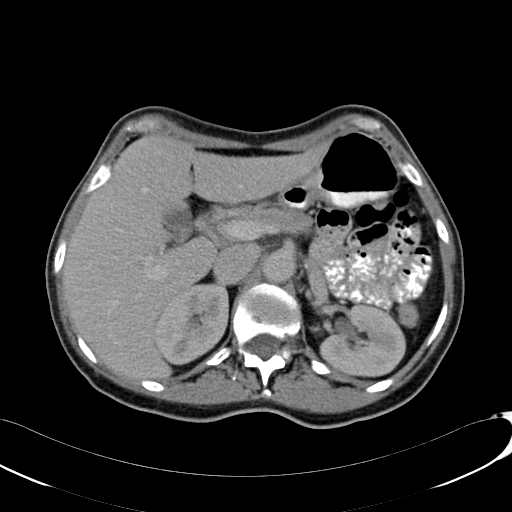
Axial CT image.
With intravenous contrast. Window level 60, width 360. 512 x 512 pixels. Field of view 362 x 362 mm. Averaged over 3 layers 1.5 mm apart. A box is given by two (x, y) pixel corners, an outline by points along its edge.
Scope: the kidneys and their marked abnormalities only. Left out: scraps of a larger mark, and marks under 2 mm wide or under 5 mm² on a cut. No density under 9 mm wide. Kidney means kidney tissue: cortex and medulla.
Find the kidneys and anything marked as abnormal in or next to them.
Right kidney tissue: outline (196, 286) (213, 286) (215, 288) (227, 290) (229, 295) (228, 325) (222, 337) (205, 354) (189, 363) (174, 365) (172, 363) (169, 363) (170, 361) (159, 351) (155, 334) (159, 321) (171, 303) (186, 289). Left kidney tissue: outline (359, 305) (371, 306) (376, 310) (382, 311) (384, 314) (388, 315) (397, 323) (404, 334) (405, 354) (402, 359) (395, 366) (379, 376) (363, 377) (340, 372) (331, 367) (323, 359) (321, 355) (322, 340) (335, 335) (343, 337) (348, 344) (354, 349) (361, 348) (367, 344) (368, 335) (365, 332) (358, 330) (348, 318) (349, 311) (353, 307), cut through its middle third.
No focal abnormality is marked in either kidney on this image.